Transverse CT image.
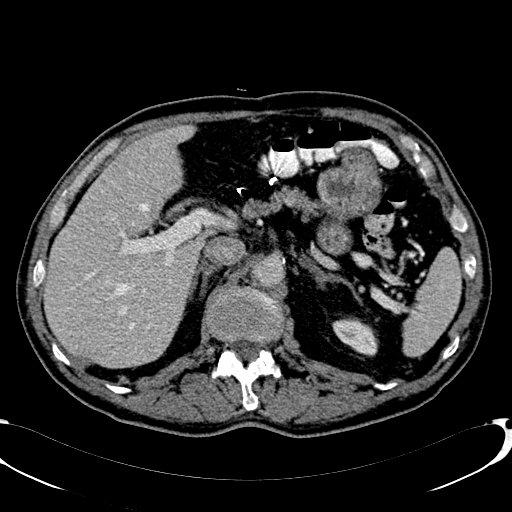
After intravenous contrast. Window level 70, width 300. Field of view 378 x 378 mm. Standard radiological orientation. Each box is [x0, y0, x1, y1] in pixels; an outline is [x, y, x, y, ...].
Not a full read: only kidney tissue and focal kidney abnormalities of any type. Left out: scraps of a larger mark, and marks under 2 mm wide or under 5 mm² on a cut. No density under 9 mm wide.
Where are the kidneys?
No right kidney on this image. Left kidney tissue: outline [340, 318, 355, 318, 356, 320, 359, 320, 364, 324, 371, 326, 375, 334, 377, 335, 378, 339, 377, 354, 372, 356, 360, 354, 353, 348, 344, 344, 336, 336, 332, 328, 332, 322, 339, 320], at the level of its upper pole.
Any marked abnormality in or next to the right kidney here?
No.
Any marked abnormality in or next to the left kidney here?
No. No focal abnormality is marked in the left kidney on this image.